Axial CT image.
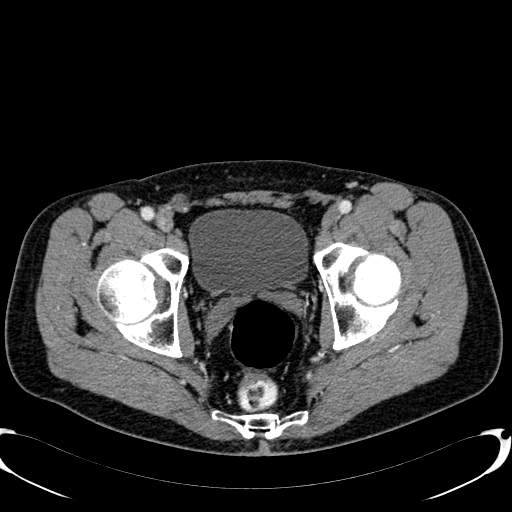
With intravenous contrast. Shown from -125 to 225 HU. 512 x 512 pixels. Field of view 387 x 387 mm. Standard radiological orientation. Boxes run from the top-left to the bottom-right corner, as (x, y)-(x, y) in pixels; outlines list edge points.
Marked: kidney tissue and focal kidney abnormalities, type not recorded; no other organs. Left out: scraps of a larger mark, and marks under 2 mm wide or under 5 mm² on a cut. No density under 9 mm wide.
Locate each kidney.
The slice lies below the level of the kidney, by roughly 21 cm; no kidney tissue is cut.
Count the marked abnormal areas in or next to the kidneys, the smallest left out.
None.